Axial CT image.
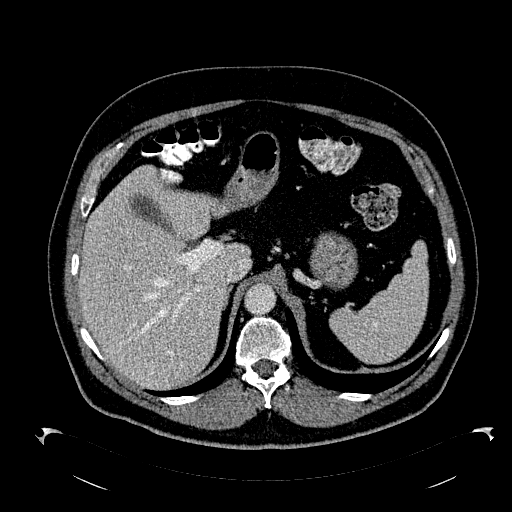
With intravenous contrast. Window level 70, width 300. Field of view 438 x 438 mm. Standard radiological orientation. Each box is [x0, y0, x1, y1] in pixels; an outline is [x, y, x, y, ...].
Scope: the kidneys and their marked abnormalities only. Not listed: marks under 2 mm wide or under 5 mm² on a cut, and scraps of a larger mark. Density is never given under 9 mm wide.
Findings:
No kidney is on this slice, which lies less than 3 cm above the level of the kidneys.